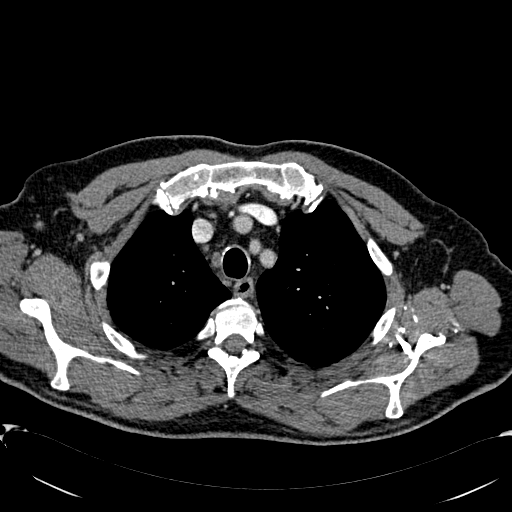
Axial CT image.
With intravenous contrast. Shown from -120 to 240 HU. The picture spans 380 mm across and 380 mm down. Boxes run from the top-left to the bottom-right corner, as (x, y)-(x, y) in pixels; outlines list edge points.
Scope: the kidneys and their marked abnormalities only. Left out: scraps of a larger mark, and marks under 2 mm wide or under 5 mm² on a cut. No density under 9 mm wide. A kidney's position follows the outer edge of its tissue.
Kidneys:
This slice is roughly 24 cm above the level of the kidney and shows no kidney.